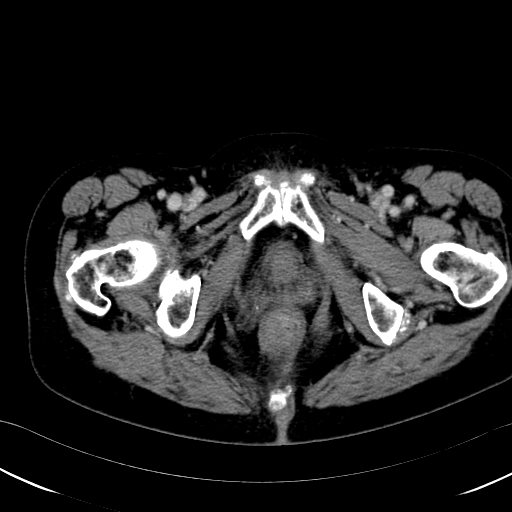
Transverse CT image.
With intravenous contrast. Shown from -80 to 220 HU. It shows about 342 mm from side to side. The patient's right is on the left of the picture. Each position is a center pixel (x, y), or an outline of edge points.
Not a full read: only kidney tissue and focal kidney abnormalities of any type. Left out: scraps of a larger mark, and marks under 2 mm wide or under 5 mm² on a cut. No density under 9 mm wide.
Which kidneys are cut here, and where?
This slice is roughly 16 cm below the level of the kidneys and shows no kidney.
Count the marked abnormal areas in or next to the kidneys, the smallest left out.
None.